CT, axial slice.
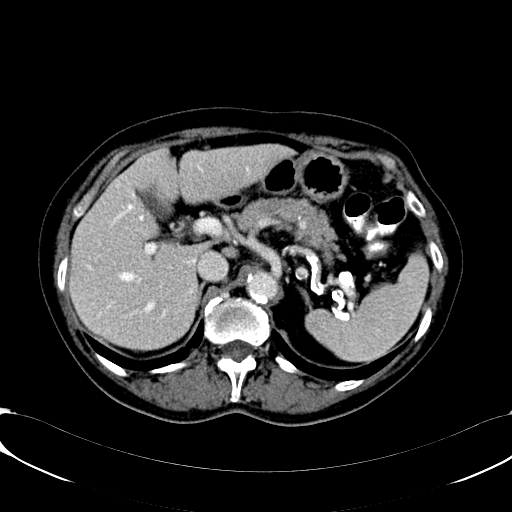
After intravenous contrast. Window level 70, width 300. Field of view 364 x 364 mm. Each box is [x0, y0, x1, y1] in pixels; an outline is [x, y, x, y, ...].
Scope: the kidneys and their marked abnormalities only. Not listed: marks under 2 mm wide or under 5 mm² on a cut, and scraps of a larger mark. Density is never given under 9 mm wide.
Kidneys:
This slice is less than 3 cm above the level of the kidneys and shows no kidney.